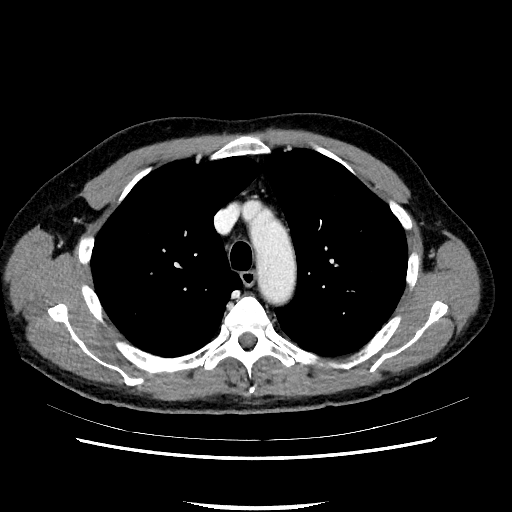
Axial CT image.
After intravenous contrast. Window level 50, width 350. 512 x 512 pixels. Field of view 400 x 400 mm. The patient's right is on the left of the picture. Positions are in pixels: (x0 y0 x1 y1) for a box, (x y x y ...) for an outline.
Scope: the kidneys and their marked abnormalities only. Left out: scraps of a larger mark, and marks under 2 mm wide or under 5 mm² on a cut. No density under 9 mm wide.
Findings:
This slice is roughly 20 cm above the level of the kidneys and shows no kidney.